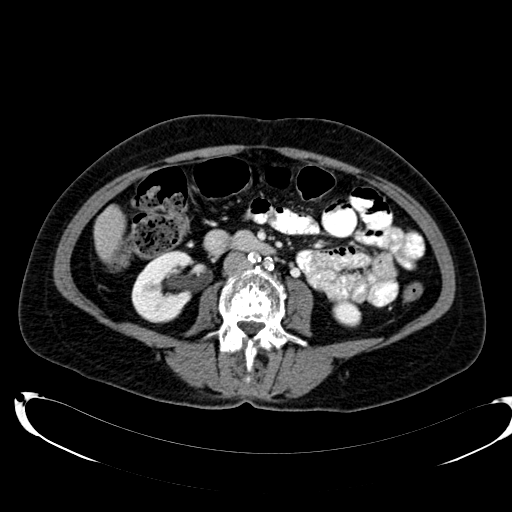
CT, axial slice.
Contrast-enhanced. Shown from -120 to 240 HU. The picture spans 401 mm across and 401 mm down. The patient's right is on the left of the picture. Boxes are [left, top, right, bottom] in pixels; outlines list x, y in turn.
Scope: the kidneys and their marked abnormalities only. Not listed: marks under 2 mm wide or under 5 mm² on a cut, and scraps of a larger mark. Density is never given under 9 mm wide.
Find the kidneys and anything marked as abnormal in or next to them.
The right renal parenchyma is at [130, 249, 195, 323]. Left kidney [332, 301, 361, 326], at the level of its lower pole.
No focal abnormality is marked in either kidney on this image.